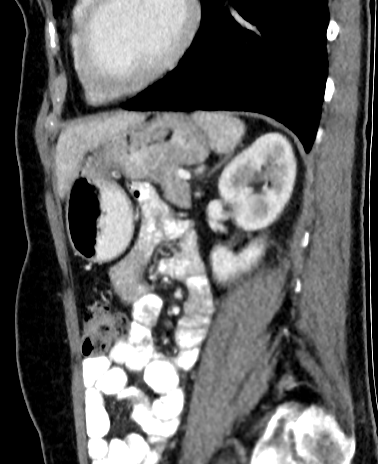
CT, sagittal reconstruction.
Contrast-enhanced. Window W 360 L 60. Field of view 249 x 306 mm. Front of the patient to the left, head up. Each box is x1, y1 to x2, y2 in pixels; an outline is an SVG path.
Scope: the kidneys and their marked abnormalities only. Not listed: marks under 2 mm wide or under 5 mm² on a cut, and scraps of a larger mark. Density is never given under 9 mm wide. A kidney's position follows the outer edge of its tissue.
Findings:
Left kidney tissue: in two parts, outline M255 241H260L263 245L262 255L258 261L249 268L241 271L239 274L232 277L228 281L220 282L215 277L212 267V254L215 249L217 247H225L235 254H238Z and outline M267 132L281 133L286 137L293 149L296 161V178L294 187L288 203L276 221L272 223L269 227L254 231H245L235 223L234 212L221 198L219 191V181L224 170L235 157Z.
No focal abnormality is marked in the left kidney on this image.